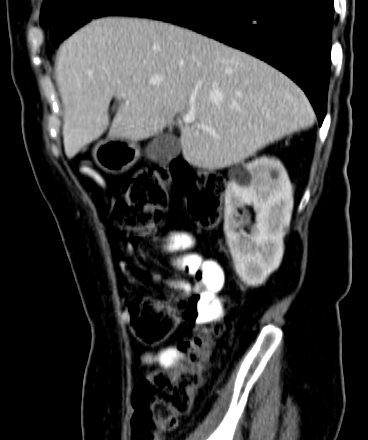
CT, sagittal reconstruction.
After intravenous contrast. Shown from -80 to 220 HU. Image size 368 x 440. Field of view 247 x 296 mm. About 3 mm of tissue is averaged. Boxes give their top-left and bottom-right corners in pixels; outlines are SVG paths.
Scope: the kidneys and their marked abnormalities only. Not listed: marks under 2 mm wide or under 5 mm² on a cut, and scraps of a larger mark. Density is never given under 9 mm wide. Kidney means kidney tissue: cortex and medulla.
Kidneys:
Right kidney tissue: outline M264 156H273L277 158L282 163L286 172L289 175L293 192V210L290 220V226L285 230L284 250L280 266L266 278V281L258 285H252L243 281L232 259L225 234V197L229 181H236L243 186H246L250 182L251 175L244 167V164L253 159Z.
The right kidney has a focal lesion of 17 x 12 mm, anterior part, outline M232 165H242L249 170L251 173V180L250 181H251L247 186L239 185L235 181H232L230 179L229 170L230 166Z; mean about 10 HU, close to water in density. 6 x 5 mm focal lesion of the right kidney, upper pole, at x1=269 y1=169 x2=279 y2=180. Focal lesion of the right kidney, at x1=283 y1=227 x2=291 y2=235; smaller than 5 mm in this plane.